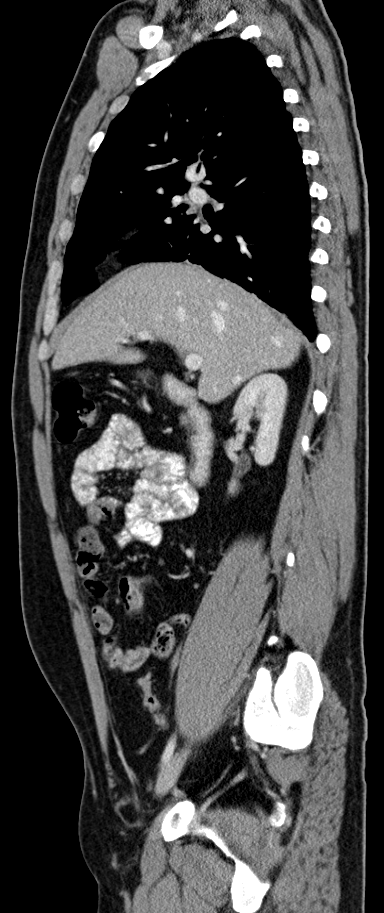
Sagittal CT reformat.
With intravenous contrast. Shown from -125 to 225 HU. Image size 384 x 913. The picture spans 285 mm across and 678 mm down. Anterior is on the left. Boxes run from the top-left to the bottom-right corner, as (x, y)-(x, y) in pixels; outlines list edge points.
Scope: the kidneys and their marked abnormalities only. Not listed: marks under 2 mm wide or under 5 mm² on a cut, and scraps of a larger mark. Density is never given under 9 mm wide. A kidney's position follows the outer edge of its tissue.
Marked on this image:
Right kidney tissue: outline (264, 374) (274, 374) (282, 381) (286, 392) (286, 402) (284, 405) (283, 418) (280, 427) (278, 444) (275, 455) (269, 464) (266, 466) (261, 466) (258, 463) (255, 456) (255, 444) (260, 427) (258, 418) (254, 415) (247, 417) (237, 416) (235, 414) (235, 404) (241, 391) (245, 386) (250, 381).
No focal abnormality is marked in the right kidney on this image.